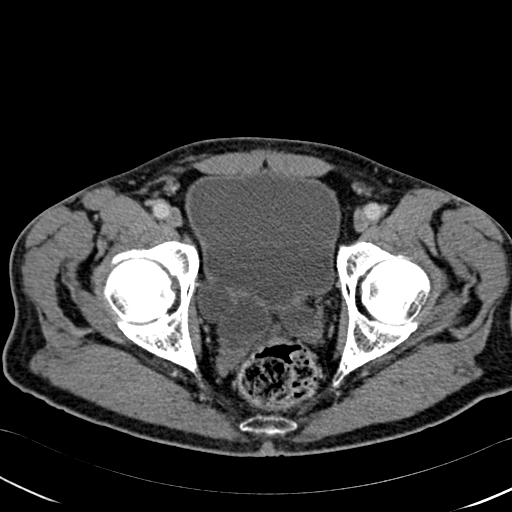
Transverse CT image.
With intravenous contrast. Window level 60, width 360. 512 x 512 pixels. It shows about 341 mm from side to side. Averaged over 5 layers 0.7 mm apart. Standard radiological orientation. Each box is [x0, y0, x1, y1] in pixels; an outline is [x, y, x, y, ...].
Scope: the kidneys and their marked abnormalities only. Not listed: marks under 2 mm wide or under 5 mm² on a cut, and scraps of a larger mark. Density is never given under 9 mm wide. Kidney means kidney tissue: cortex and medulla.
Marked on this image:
No kidney is on this slice, which lies about 17 cm below the level of the kidneys.